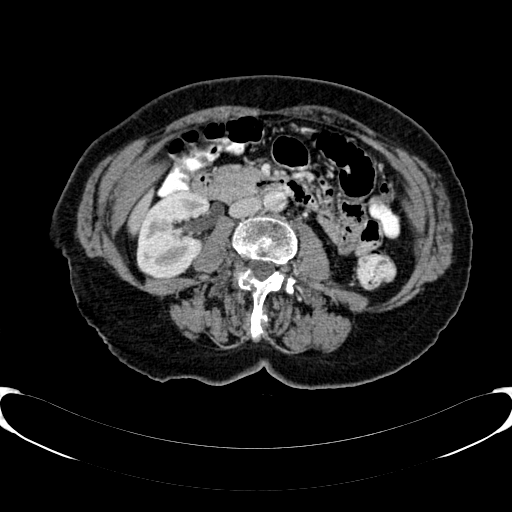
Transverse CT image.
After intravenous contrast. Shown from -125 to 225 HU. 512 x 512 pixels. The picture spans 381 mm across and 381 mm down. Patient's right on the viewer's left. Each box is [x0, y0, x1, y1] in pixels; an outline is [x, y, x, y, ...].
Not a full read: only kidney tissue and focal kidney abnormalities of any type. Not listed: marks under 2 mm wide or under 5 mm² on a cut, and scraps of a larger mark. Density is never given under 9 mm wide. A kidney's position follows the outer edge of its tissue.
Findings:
Right kidney [135, 191, 211, 279], at the level of its middle third. The left kidney is not seen on this cut.
No focal abnormality is marked in the right kidney on this image.